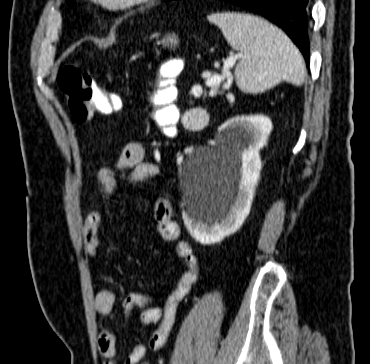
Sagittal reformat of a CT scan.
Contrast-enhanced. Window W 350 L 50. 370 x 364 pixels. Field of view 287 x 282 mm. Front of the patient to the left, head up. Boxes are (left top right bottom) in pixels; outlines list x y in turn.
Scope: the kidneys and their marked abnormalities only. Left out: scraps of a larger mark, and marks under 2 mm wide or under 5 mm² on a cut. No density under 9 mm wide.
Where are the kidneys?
Left kidney tissue: (180 112 274 248).
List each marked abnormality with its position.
No focal abnormality is marked in the left kidney on this image.